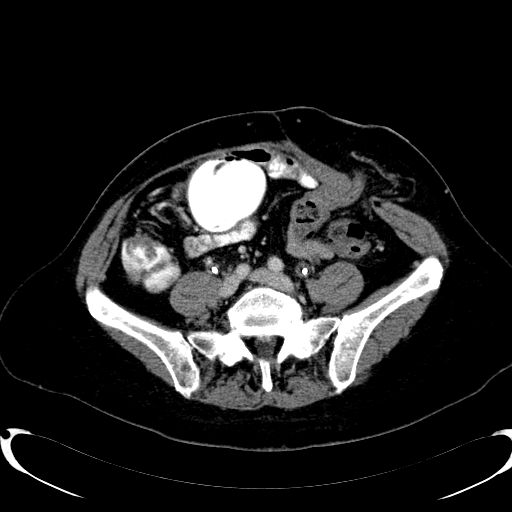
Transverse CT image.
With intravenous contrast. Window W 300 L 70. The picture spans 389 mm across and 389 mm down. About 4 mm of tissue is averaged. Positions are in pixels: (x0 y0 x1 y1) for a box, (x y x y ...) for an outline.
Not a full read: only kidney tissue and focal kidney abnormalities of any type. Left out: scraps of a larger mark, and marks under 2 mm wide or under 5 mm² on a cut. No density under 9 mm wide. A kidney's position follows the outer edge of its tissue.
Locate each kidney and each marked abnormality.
This slice is about 6 cm below the level of the kidneys and shows no kidney.